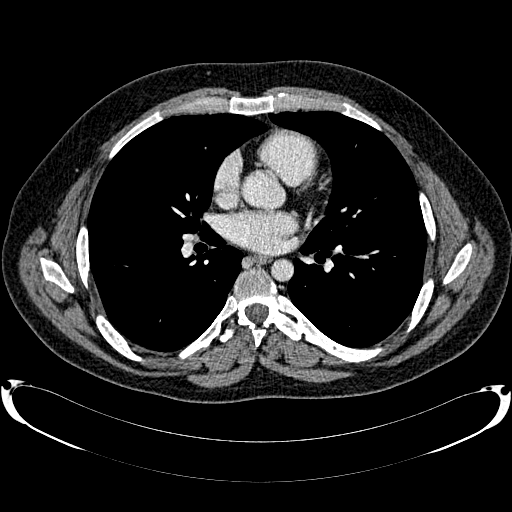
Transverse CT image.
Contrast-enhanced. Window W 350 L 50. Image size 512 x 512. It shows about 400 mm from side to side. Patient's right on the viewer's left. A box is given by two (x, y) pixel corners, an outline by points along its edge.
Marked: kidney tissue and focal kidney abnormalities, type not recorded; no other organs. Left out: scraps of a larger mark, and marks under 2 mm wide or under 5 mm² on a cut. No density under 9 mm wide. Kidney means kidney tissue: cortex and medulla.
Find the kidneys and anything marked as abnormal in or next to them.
No kidney is on this slice, which lies about 15 cm above the level of the kidneys.